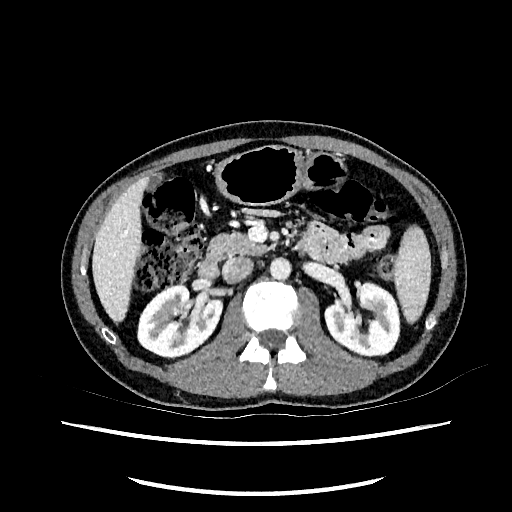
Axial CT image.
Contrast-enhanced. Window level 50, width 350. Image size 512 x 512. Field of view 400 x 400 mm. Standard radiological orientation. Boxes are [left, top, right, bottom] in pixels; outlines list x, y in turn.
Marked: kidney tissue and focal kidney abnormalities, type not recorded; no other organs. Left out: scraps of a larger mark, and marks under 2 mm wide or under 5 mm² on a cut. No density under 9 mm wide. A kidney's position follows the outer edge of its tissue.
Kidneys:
Right kidney [138, 285, 224, 359], cut through its middle third. Left kidney [323, 281, 403, 358], at the level of its middle third.
No focal lesion is recorded in either kidney on this cut.